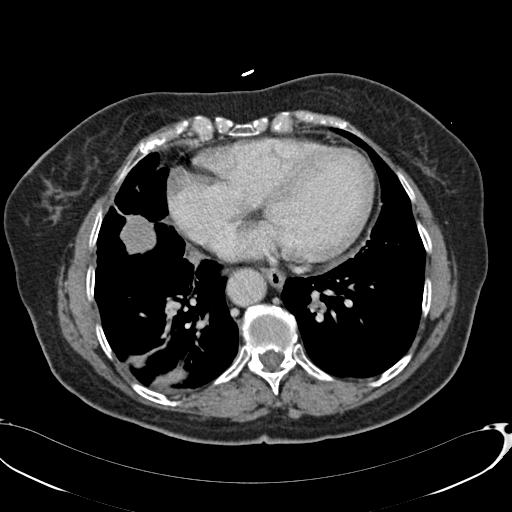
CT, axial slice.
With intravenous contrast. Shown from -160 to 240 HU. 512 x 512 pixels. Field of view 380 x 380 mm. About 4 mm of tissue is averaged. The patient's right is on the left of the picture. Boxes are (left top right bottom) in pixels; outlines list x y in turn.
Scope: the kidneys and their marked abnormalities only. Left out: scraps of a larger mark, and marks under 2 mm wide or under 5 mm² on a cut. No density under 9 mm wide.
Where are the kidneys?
The slice lies above the level of the kidneys, by roughly 9 cm; no kidney tissue is cut.
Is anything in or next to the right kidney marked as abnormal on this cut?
No.
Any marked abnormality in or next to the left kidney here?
No.